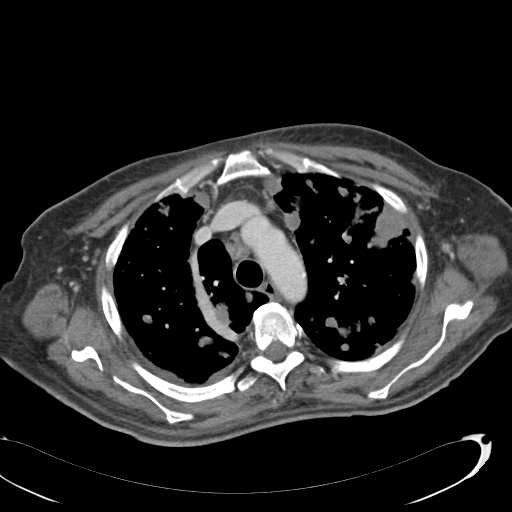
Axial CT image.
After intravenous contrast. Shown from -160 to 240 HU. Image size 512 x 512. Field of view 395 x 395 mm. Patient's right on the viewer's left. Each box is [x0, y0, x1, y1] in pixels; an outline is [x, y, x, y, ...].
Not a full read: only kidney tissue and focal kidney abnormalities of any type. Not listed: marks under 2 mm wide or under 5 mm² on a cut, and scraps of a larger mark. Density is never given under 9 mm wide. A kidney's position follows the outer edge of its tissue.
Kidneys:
This slice is roughly 19 cm above the level of the kidneys and shows no kidney.